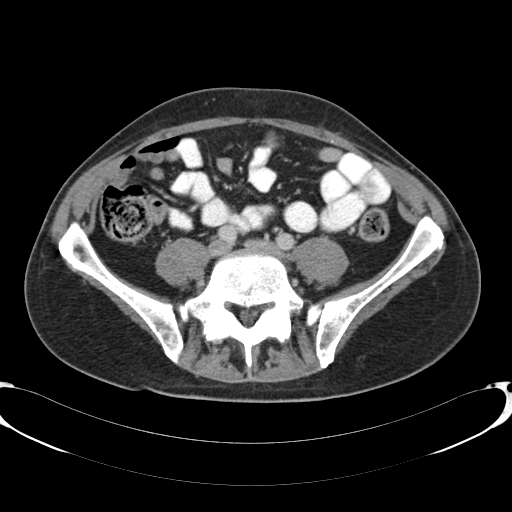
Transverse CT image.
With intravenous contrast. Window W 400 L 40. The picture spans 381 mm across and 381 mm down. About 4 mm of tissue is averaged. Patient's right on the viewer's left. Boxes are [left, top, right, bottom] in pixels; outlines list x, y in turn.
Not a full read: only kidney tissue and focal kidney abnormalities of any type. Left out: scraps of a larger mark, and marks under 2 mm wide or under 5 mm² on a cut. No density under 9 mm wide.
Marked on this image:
This slice is roughly 6 cm below the level of the kidneys and shows no kidney.